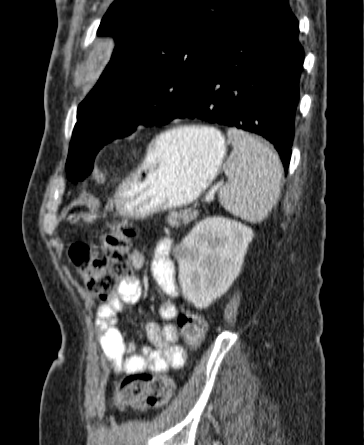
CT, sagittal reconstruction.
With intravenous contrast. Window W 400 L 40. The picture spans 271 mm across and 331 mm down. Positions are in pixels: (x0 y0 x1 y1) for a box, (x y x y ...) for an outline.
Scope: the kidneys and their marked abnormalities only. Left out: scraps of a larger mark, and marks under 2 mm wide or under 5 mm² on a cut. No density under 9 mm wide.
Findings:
Left kidney tissue: (176 216 255 310).
[{"finding": "focal abnormality", "kidney": "left", "site": "anterior part", "size": "11 by 8 mm", "location": "(172 244 184 261)"}]